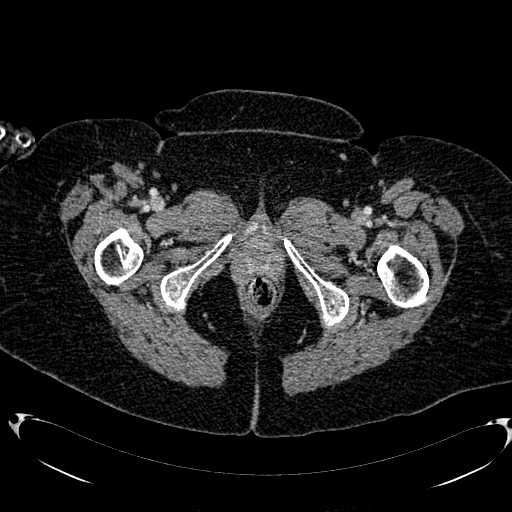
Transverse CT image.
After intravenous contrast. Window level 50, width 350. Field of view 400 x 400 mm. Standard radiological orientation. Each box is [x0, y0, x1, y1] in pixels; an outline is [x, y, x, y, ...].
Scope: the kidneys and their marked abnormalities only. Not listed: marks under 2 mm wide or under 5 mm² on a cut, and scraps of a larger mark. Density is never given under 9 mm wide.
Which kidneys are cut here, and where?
No kidney is on this slice, which lies roughly 18 cm below the level of the kidneys.
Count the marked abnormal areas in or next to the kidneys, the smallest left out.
None.